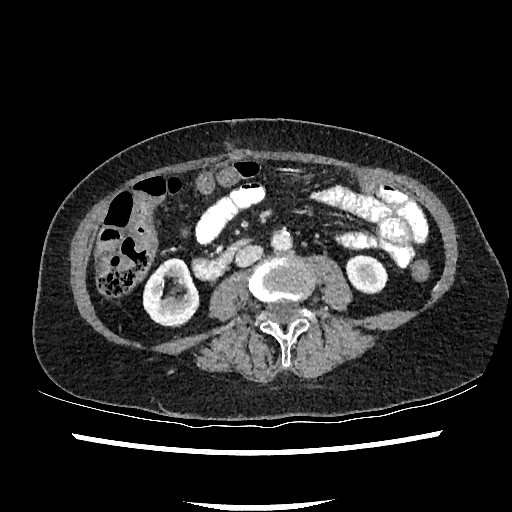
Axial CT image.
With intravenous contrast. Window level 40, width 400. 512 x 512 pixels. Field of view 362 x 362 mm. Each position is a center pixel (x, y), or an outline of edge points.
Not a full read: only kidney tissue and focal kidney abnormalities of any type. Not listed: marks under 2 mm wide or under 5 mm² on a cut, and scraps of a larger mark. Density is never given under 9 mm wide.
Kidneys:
Right kidney tissue: outline (171, 259) (179, 259) (183, 261) (186, 265) (190, 280) (194, 288) (197, 290) (199, 299) (199, 304) (196, 308) (194, 315) (183, 323) (177, 325) (169, 325) (159, 322) (154, 318) (151, 318) (150, 314) (145, 310) (143, 306) (143, 293) (150, 277) (163, 262), cut through its lower pole. Left kidney tissue: outline (361, 256) (375, 259) (384, 267) (384, 271) (387, 276) (387, 282) (381, 291) (373, 293) (363, 292) (354, 287) (348, 275) (348, 263) (353, 258); the slice crosses its lower pole.
No focal abnormality is marked in either kidney on this image.